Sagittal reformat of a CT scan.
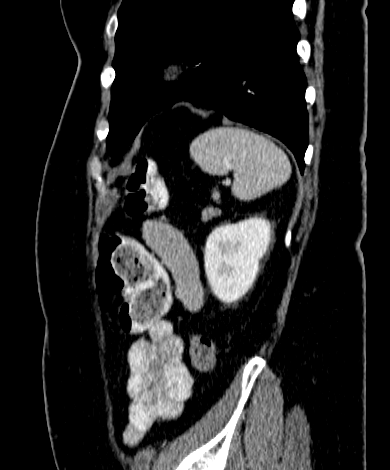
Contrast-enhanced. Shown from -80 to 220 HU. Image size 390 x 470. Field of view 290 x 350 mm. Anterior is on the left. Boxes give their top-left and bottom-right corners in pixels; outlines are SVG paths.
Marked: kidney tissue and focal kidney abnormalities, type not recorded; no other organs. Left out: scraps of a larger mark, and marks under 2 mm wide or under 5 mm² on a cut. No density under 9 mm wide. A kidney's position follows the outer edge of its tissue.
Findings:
Left kidney tissue: x1=203 y1=216 x2=273 y2=308.